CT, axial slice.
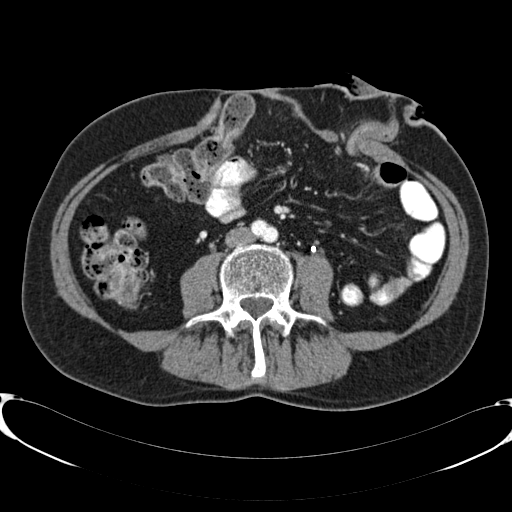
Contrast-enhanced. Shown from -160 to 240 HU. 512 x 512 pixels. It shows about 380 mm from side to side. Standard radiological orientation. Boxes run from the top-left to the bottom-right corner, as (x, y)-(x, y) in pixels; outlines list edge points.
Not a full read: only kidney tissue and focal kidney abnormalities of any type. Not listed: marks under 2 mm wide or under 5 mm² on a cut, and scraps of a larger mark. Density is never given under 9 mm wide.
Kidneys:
This slice is less than 3 cm below the level of the kidneys and shows no kidney.